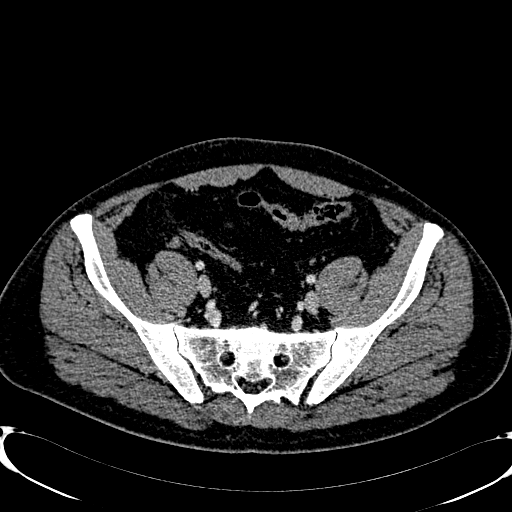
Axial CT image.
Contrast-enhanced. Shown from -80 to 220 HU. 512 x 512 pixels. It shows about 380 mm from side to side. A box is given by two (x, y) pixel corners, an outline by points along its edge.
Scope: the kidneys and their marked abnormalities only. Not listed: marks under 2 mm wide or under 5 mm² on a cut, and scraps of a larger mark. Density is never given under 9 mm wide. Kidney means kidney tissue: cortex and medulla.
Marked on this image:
No kidney is on this slice, which lies roughly 14 cm below the level of the kidneys.